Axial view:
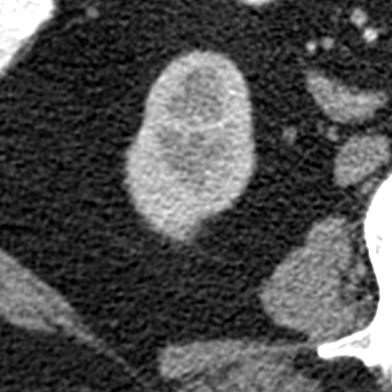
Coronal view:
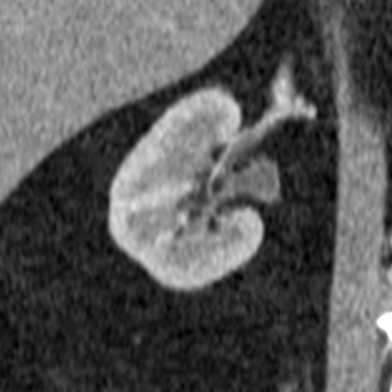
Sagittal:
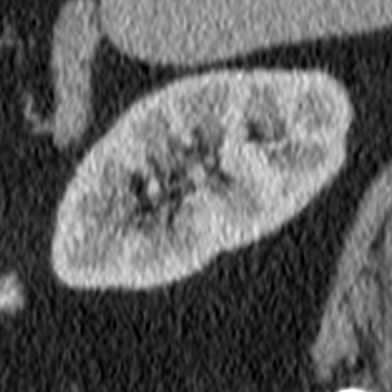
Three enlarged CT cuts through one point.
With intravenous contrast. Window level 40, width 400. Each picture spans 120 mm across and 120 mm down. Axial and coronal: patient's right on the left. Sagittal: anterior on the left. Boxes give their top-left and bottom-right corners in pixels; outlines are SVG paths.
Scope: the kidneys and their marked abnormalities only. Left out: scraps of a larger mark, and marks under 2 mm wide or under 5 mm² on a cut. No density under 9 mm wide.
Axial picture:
Right kidney tissue: outline M188 53H210L218 58H223L242 74V79L247 87L249 133L254 144V171L245 182L239 196L227 208L223 209L217 218L193 234L167 236L160 234L149 226L134 205V200L129 193V188L124 178V162L129 149L139 134V129L147 109V96L154 82L167 66H170Z.
No focal abnormality is marked in the right kidney on this image.
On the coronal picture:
Right kidney tissue: outline M206 88H218L232 96L238 105L240 131L233 137L217 144L209 152L188 194L180 202L179 205L188 218V224L198 227L211 226L219 218L242 207H249L259 213L262 223V243L243 265L202 289L169 290L137 262L130 260L114 240L111 231L112 183L114 174L124 159L164 114L188 94Z.
No focal abnormality is marked in the right kidney on this image.
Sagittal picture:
Right kidney tissue: outline M223 69H297L327 75L338 80L343 85L349 96L344 161L330 183L308 206L257 245L243 246L235 251H228L221 256H217L185 280L174 281L168 285L151 290L85 291L62 284L53 262L51 242L66 184L82 162L106 135L109 129L138 100L177 79H184L191 75Z.
No abnormality is recorded in the right kidney on this cut.